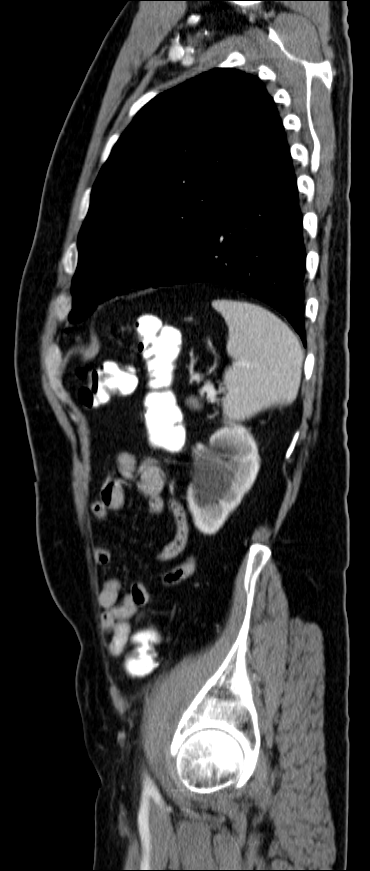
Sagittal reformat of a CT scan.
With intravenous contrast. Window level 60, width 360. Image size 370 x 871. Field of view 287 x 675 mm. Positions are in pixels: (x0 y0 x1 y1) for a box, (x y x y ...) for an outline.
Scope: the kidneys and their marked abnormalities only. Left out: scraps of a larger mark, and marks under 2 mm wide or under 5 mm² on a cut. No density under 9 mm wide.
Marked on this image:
Left kidney (186 426 262 537).
No focal abnormality is marked in the left kidney on this image.